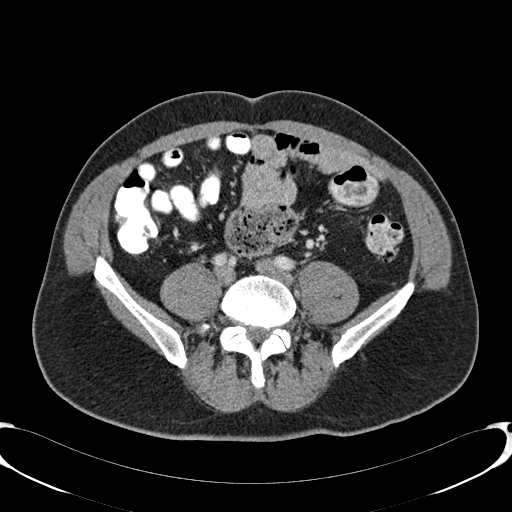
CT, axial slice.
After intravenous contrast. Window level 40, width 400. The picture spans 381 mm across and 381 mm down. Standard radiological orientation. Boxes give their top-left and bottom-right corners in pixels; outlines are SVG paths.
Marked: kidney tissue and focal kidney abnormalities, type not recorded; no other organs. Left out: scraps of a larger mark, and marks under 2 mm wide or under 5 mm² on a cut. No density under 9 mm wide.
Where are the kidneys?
This slice is about 6 cm below the level of the kidneys and shows no kidney.
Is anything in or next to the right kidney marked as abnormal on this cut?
No.
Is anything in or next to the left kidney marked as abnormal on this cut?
No.